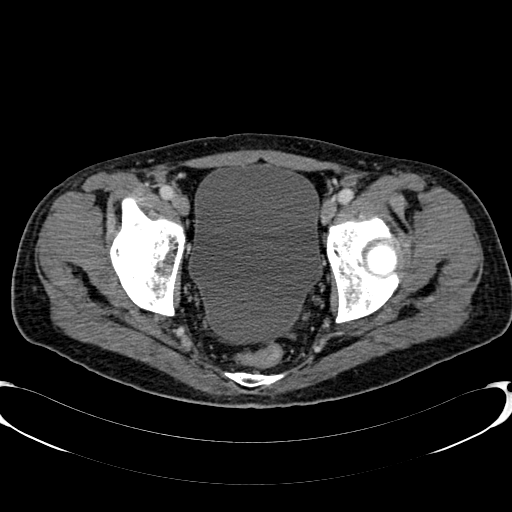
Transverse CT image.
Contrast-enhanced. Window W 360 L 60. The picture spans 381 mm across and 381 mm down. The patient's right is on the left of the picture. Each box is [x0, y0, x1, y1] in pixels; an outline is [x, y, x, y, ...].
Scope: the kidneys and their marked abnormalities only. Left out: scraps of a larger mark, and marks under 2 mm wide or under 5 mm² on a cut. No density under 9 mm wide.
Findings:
No kidney is on this slice, which lies about 17 cm below the level of the kidneys.